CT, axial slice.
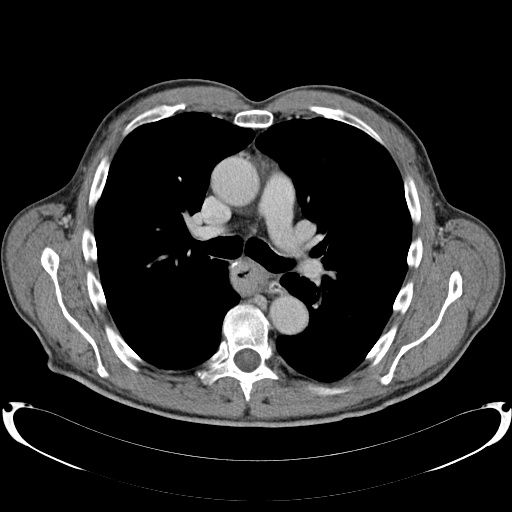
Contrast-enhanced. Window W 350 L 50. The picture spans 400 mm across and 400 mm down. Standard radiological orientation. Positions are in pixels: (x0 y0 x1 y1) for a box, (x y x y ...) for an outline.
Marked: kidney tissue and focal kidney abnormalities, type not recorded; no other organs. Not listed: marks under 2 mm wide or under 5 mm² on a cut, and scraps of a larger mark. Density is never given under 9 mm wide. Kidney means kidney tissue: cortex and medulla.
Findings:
No kidney is on this slice, which lies about 11 cm above the level of the kidneys.